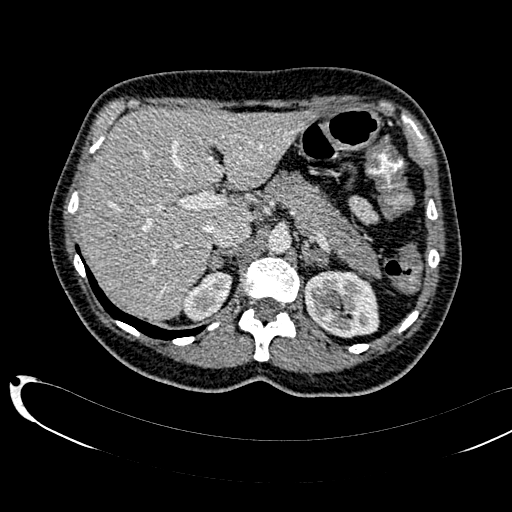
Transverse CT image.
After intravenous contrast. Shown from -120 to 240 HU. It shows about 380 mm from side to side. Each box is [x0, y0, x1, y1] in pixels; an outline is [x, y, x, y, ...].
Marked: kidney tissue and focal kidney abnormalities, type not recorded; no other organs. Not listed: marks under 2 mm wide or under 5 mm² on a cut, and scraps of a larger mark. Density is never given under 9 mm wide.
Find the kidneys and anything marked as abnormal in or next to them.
Right kidney tissue: [183, 272, 233, 322]; the slice crosses its upper pole. Left kidney tissue: [303, 271, 379, 340], at the level of its upper pole.
No focal abnormality is marked in either kidney on this image.